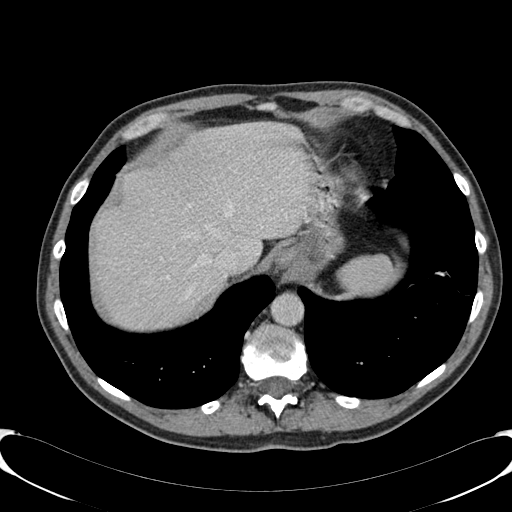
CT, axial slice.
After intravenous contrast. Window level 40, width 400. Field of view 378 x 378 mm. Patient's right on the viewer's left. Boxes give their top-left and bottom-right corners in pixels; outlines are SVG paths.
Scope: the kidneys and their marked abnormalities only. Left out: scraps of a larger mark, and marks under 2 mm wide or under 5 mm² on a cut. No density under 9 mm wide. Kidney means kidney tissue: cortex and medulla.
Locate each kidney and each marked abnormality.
No kidney is on this slice, which lies about 4 cm above the level of the kidney.